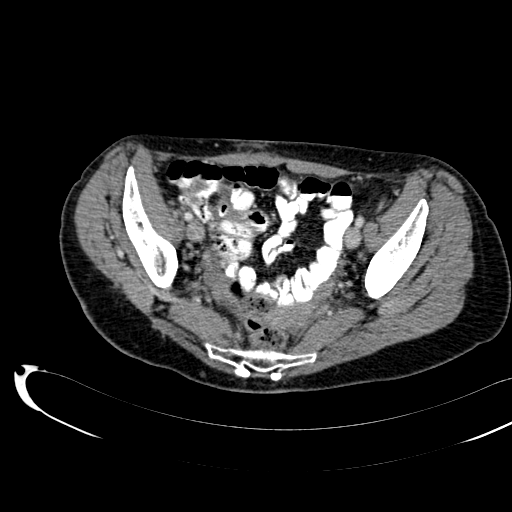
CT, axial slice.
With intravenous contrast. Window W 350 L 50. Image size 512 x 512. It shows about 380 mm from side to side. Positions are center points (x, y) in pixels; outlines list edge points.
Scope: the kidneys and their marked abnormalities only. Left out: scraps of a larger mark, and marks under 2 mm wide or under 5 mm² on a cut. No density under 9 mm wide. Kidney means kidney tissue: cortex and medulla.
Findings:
This slice is roughly 14 cm below the level of the kidneys and shows no kidney.